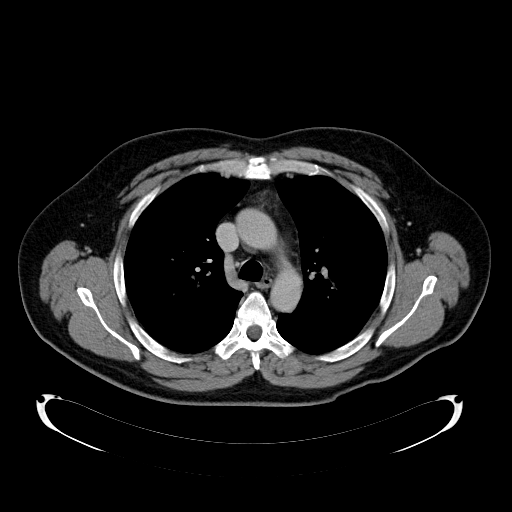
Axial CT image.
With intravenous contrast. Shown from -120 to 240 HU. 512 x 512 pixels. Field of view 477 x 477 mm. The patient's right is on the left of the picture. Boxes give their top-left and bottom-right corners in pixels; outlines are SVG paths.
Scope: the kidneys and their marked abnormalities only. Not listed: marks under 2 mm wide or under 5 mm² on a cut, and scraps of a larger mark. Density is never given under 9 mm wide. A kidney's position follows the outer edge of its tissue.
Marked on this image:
The slice lies above the level of the kidneys, by roughly 18 cm; no kidney tissue is cut.